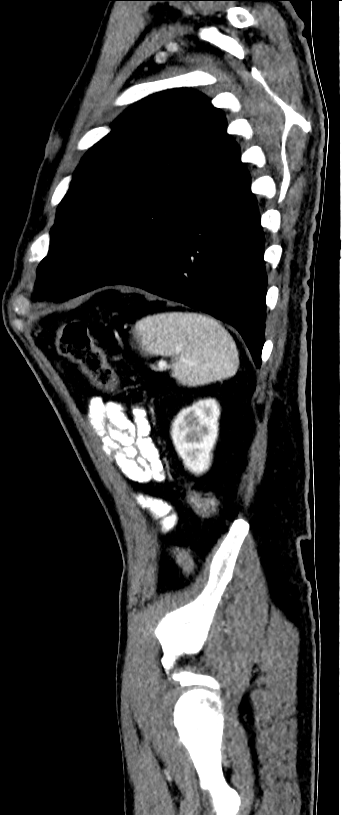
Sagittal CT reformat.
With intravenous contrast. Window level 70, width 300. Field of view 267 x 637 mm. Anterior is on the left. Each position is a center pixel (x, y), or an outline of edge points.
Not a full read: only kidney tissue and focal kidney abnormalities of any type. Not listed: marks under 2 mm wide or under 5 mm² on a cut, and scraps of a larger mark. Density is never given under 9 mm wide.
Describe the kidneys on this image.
Left kidney tissue: outline (204, 398) (215, 398) (219, 401) (221, 407) (221, 417) (218, 426) (217, 445) (213, 452) (213, 463) (205, 473) (200, 475) (189, 473) (183, 466) (176, 454) (171, 438) (170, 426) (172, 421) (181, 409) (185, 408) (198, 399).
The left kidney shows no marked focal lesion here.